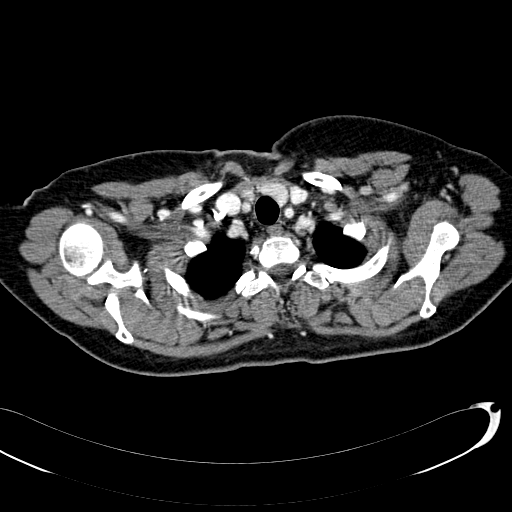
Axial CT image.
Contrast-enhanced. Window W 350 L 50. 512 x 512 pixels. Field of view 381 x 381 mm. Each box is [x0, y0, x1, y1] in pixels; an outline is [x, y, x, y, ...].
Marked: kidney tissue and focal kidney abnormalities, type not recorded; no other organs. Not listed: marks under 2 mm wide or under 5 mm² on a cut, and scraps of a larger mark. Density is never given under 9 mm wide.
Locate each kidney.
The slice lies above the level of the kidneys, by roughly 26 cm; no kidney tissue is cut.
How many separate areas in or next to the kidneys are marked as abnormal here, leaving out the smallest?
None.